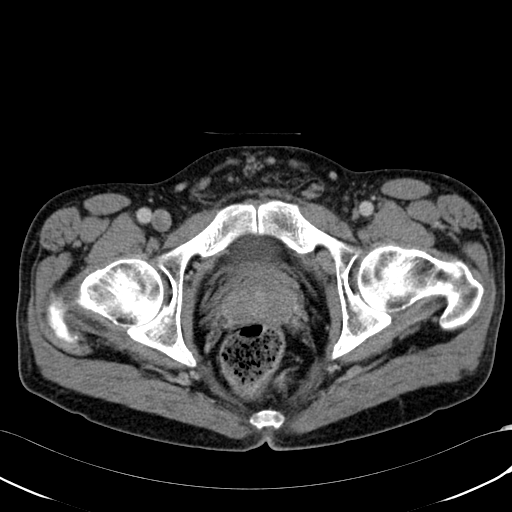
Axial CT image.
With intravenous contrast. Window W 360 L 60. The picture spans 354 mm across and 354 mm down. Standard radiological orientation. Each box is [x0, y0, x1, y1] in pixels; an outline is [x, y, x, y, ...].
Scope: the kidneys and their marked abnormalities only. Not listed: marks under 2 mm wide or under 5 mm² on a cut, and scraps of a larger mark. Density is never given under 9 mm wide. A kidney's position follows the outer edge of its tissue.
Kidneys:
This slice is roughly 18 cm below the level of the kidneys and shows no kidney.